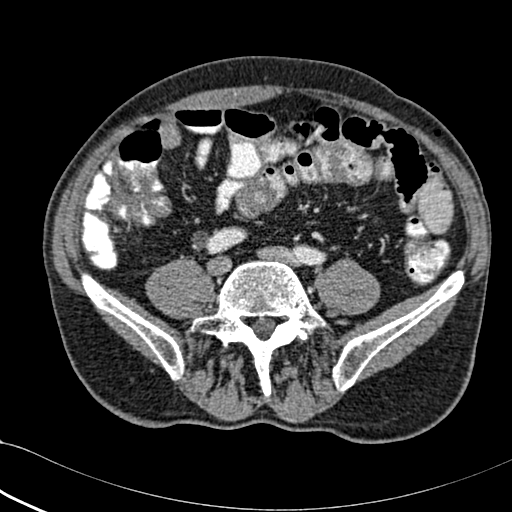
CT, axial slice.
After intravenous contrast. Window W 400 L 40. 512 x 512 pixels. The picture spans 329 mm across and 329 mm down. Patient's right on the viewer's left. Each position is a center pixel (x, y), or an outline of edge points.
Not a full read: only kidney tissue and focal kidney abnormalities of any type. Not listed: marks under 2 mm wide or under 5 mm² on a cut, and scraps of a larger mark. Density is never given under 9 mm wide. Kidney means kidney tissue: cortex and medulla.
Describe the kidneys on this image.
This slice is roughly 5 cm below the level of the kidney and shows no kidney.